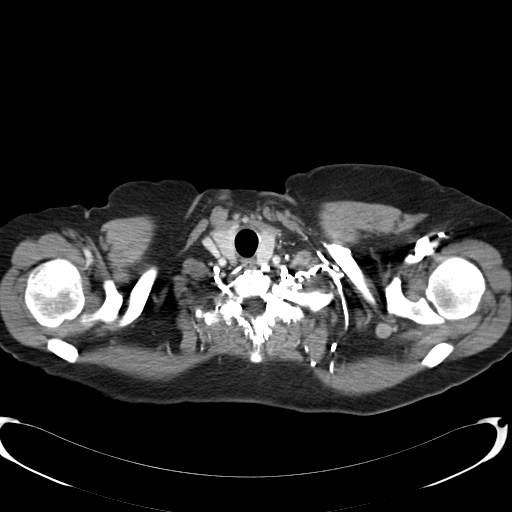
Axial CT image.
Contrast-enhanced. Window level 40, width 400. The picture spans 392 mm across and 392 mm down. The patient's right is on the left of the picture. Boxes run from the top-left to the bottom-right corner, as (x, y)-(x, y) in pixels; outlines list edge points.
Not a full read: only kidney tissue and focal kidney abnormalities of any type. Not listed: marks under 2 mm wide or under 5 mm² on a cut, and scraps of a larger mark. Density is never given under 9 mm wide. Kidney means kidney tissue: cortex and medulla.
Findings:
The slice lies above the level of the kidneys, by roughly 29 cm; no kidney tissue is cut.